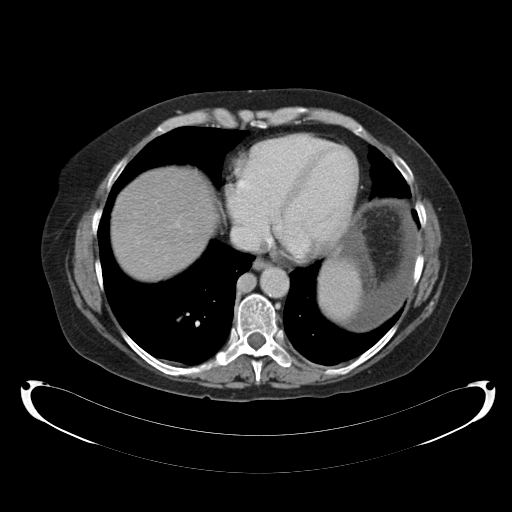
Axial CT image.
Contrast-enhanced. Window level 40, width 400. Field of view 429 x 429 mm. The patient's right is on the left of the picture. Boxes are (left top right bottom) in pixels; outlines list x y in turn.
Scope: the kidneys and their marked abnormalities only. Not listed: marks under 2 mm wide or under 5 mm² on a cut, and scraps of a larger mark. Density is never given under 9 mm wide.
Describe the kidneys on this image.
No kidney is on this slice, which lies about 7 cm above the level of the kidney.